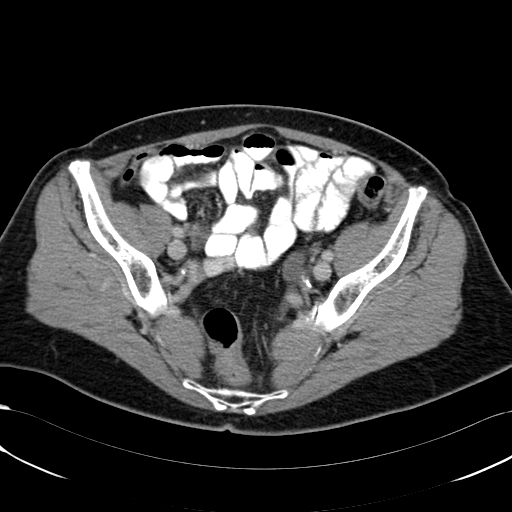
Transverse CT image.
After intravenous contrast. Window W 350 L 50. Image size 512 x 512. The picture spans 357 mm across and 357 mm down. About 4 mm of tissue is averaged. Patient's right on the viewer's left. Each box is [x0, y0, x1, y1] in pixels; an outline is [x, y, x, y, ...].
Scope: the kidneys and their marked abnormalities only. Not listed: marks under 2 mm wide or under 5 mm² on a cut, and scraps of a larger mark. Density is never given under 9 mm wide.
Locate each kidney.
This slice is about 7 cm below the level of the kidneys and shows no kidney.
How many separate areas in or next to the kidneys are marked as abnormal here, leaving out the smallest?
None.